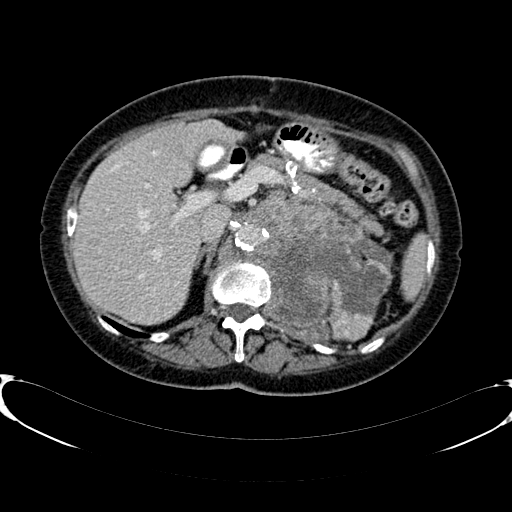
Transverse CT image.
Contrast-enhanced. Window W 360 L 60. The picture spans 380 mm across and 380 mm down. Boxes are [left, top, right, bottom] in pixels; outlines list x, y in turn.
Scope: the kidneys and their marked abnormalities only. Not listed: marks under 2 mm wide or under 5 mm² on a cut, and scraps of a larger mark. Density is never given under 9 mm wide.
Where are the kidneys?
No kidney is on this slice, which lies less than 3 cm above the level of the kidney.
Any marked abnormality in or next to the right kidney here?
No.
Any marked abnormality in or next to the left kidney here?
No.